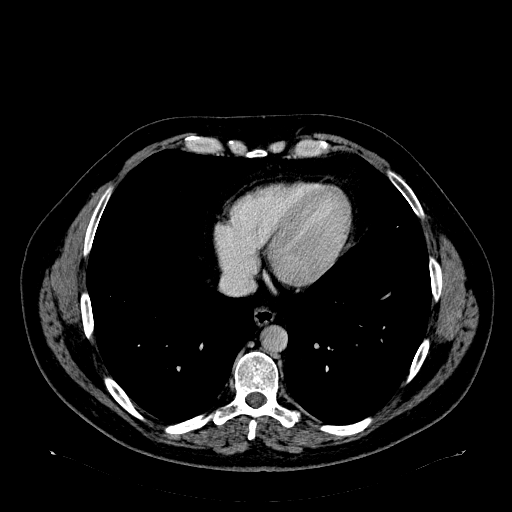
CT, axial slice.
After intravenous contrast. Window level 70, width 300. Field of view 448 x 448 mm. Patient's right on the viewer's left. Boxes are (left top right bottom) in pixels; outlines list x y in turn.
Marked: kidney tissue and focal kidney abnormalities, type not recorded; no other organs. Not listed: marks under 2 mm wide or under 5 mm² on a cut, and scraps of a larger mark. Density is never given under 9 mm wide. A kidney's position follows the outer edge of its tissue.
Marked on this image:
This slice is roughly 9 cm above the level of the kidneys and shows no kidney.